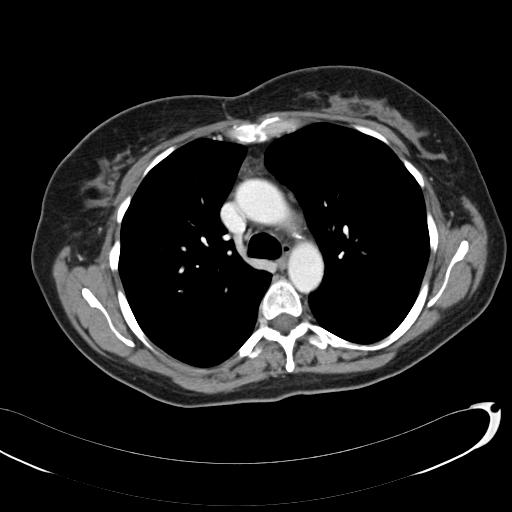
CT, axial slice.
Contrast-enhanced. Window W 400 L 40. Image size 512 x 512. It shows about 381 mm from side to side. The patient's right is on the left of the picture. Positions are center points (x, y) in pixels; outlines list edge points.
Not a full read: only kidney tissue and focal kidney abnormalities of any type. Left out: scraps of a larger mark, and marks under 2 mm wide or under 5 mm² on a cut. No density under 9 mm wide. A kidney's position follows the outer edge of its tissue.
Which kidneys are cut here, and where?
The slice lies above the level of the kidneys, by about 18 cm; no kidney tissue is cut.
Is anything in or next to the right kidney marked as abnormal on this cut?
No.
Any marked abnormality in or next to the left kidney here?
No.